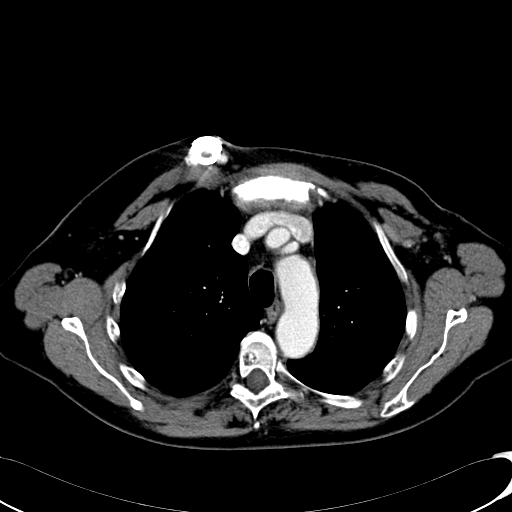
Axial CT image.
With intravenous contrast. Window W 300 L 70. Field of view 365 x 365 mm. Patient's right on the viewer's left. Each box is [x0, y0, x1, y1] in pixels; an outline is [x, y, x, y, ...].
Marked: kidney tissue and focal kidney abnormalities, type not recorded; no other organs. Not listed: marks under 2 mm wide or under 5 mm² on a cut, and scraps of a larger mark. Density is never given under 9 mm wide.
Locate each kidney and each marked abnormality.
The slice lies above the level of the kidneys, by about 17 cm; no kidney tissue is cut.